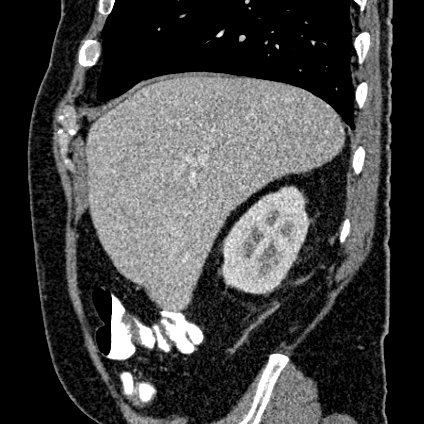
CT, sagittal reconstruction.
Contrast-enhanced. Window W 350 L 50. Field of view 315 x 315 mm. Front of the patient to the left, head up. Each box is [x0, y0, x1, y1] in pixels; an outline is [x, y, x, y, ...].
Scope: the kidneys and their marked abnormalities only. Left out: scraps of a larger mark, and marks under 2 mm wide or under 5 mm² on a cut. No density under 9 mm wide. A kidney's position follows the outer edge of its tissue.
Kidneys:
The right renal parenchyma is at [220, 187, 310, 295].
The right kidney shows no marked focal lesion here.